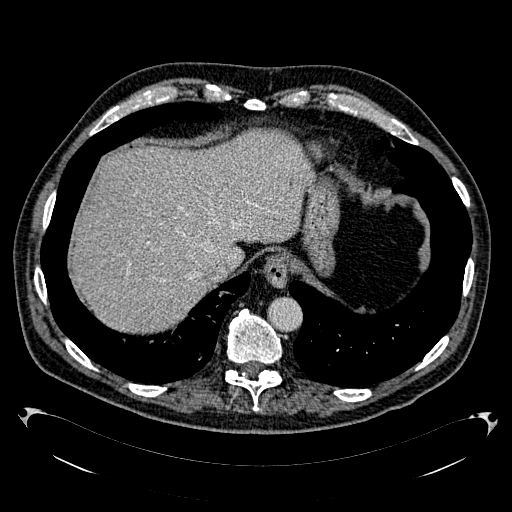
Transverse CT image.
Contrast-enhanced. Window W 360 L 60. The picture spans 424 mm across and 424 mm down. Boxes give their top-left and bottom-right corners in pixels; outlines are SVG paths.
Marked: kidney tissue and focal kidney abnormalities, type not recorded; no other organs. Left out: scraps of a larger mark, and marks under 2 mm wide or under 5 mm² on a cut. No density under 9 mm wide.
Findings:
This slice is roughly 5 cm above the level of the kidney and shows no kidney.